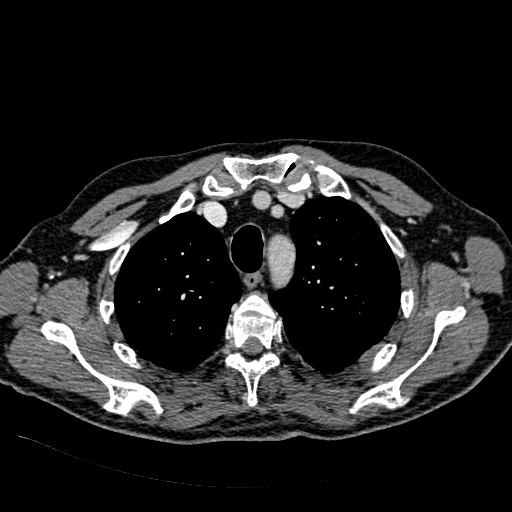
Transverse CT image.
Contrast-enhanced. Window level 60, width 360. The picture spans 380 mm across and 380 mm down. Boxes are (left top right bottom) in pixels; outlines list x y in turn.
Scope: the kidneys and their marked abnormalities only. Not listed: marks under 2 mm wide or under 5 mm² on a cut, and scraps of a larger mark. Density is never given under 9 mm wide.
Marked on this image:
No kidney is on this slice, which lies roughly 22 cm above the level of the kidneys.